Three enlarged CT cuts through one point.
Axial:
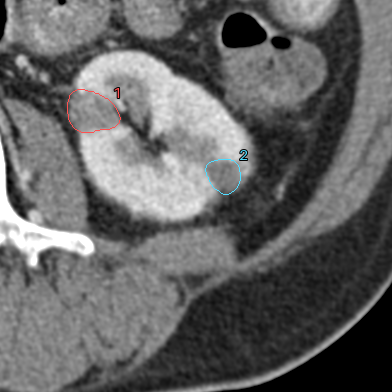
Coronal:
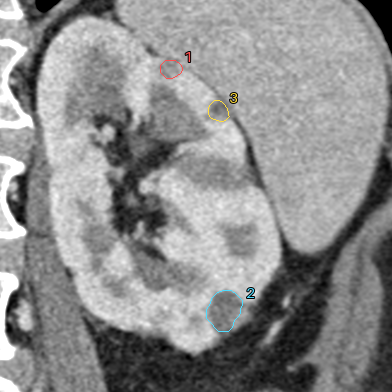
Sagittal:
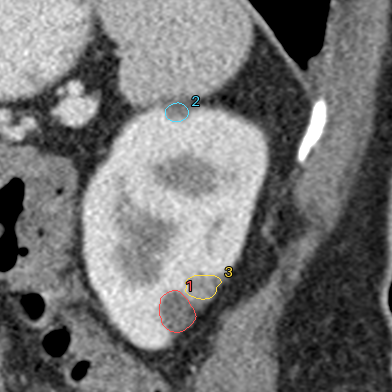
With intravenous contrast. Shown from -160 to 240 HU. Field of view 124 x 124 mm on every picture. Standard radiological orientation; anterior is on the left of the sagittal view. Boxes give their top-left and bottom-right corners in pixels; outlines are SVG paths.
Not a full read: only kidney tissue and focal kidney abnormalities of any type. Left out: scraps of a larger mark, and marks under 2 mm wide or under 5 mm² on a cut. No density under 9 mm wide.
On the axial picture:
Left kidney tissue: outline M121 51L145 54L155 61L165 64L173 73L199 86L213 96L228 111L232 119L242 126L250 140L253 155V171L243 185L238 183V168L233 162L219 161L212 163L207 169L208 175L214 186L226 193V198L209 205L200 213L185 220H159L155 217H148L130 211L115 198L106 194L93 181L87 165L83 160L80 137L78 135L80 130L93 131L100 128H109L121 121L128 126L137 138L142 152L149 157L156 158L164 151L166 146L165 142L160 137L152 134L146 120L138 121L127 112L119 115L107 100L93 93L76 91L75 82L81 71L88 64L95 61L98 56L114 54Z; the slice crosses its lower pole.
1. Lesion of the left kidney, medial part, 17 x 13 mm, about 65 HU inside, hypodense to the adjacent parenchyma (135 HU).
2. Lesion of the left kidney, posterolateral part, 11 x 10 mm, average density 35 HU, lower than the kidney tissue beside it (about 120 HU).
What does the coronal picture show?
Left kidney tissue: outline M81 14L106 18L134 35L144 48L162 60V69L167 76L175 75L182 68H187L208 86L210 96L213 100L210 114L217 119H229L233 121L241 132L247 151V163L252 181L265 194L278 226L282 246V261L277 272L259 300L252 307L248 316L240 321L237 317L241 301L235 295L230 292H224L218 294L213 299L208 311V317L223 333L217 342L202 349L186 350L172 343L164 336L133 332L103 324L91 313L82 301L72 271L61 255L51 215V170L41 131L39 80L42 64L46 60L52 42L64 26Z.
1. Lesion of the left kidney, lateral upper pole, 6 x 5 mm.
2. 12 x 10 mm lesion of the left kidney, lateral lower pole.
3. The left kidney has a lesion of 6 x 5 mm, lateral part.
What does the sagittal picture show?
Left kidney tissue: outline M197 108L222 112L254 125L266 139L268 153L266 175L263 186L258 193L253 217L245 236L242 252L237 258L232 270L222 280L211 277H197L188 283V291L190 293L205 298L198 314L193 313L179 293L167 295L162 300V316L164 323L175 331V334L172 340L164 346L147 349L131 342L114 325L98 298L92 280L87 272L84 254L85 192L96 171L105 163L114 144L121 136L127 124L139 115L149 114L158 110H163L171 119L179 120L189 110Z.
1. 12 x 10 mm lesion of the left kidney, posterior lower pole.
2. 6 x 5 mm lesion of the left kidney.
3. The left kidney has a lesion of 11 x 7 mm, posterior lower pole.
Axial x1=205 y1=159 x2=241 y2=195, coronal x1=206 y1=290 x2=243 y2=332 and sagittal x1=159 y1=290 x2=197 y2=333 show the same lesion: left kidney, posterolateral lower pole, 10 x 11 x 12 mm (transverse x AP x craniocaudal).